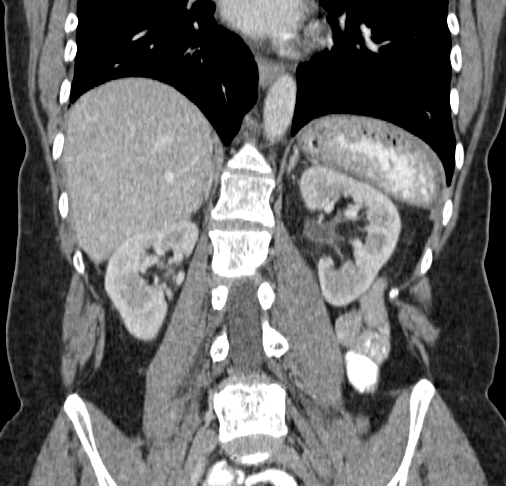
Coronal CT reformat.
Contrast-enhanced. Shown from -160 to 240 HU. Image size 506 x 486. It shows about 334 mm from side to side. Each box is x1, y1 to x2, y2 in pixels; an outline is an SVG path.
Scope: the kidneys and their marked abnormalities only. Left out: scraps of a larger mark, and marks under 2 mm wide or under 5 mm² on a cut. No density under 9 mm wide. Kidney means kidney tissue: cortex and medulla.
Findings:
The right renal parenchyma is at x1=103 y1=218 x2=201 y2=343. Left kidney x1=297 y1=166 x2=402 y2=309.
No focal lesion is recorded in either kidney on this cut.